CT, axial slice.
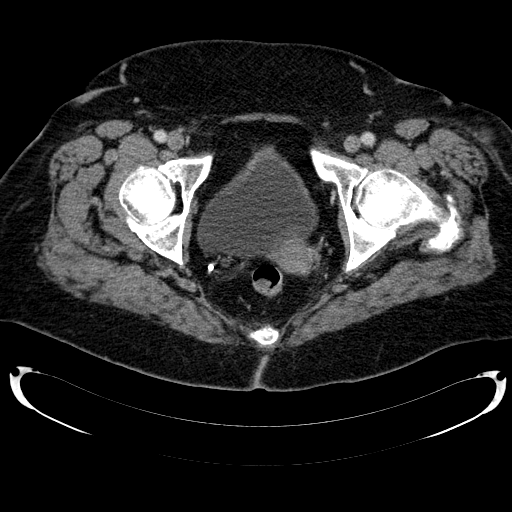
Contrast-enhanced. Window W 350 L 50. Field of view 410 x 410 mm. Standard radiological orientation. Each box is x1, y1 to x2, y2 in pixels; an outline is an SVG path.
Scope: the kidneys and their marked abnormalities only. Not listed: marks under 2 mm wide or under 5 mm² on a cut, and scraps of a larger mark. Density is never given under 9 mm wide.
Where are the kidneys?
The slice lies below the level of the kidney, by roughly 15 cm; no kidney tissue is cut.
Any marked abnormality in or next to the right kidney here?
No.
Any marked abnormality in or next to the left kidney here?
No.